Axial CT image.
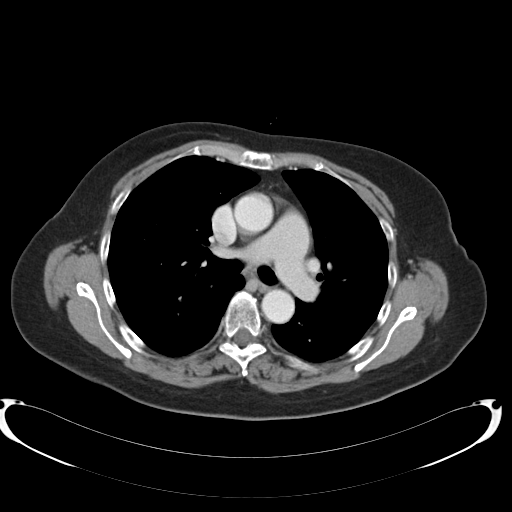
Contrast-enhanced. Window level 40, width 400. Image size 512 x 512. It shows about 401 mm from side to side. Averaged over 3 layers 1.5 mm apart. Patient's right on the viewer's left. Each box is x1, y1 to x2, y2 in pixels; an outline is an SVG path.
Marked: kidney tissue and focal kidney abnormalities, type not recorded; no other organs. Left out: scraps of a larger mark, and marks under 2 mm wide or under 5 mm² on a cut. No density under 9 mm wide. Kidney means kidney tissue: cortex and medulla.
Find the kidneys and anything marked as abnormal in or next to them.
The slice lies above the level of the kidneys, by about 15 cm; no kidney tissue is cut.